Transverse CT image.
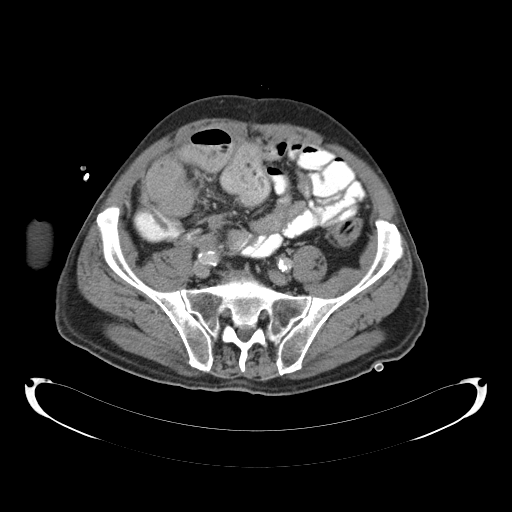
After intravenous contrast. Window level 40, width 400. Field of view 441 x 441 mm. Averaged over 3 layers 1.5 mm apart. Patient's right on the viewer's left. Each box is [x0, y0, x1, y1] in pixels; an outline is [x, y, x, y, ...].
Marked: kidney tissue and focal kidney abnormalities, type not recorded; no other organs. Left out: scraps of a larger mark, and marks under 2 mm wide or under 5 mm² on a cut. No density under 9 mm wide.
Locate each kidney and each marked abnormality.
No kidney is on this slice, which lies roughly 3 cm below the level of the kidneys.